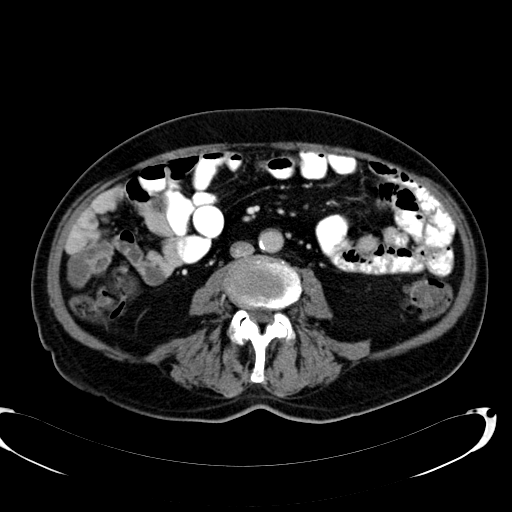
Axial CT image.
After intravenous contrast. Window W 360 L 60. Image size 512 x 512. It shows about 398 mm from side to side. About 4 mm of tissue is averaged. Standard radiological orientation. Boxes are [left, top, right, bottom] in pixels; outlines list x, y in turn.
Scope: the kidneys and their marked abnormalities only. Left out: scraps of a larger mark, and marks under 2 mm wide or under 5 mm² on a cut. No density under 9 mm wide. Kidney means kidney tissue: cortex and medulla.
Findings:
This slice is less than 3 cm below the level of the kidneys and shows no kidney.